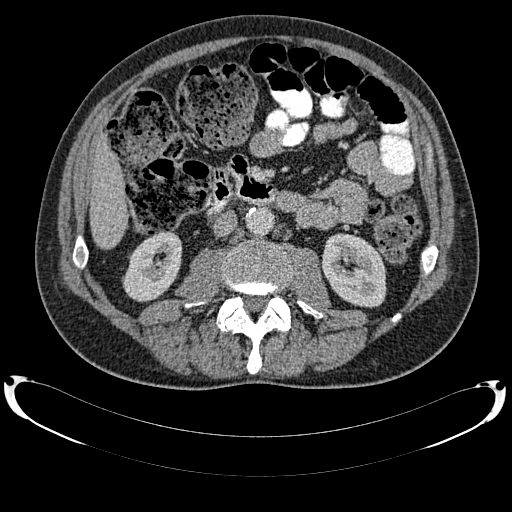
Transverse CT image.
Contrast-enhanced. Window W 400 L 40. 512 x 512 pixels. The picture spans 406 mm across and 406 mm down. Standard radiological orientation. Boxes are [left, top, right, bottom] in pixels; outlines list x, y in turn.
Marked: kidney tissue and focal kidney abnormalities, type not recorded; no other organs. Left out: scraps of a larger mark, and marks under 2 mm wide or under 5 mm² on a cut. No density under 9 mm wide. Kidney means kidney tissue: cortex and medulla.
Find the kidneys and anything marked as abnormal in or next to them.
Right kidney tissue: [122, 231, 184, 304]; the slice crosses its lower pole. Left kidney [320, 232, 388, 309].
No focal abnormality is marked in either kidney on this image.